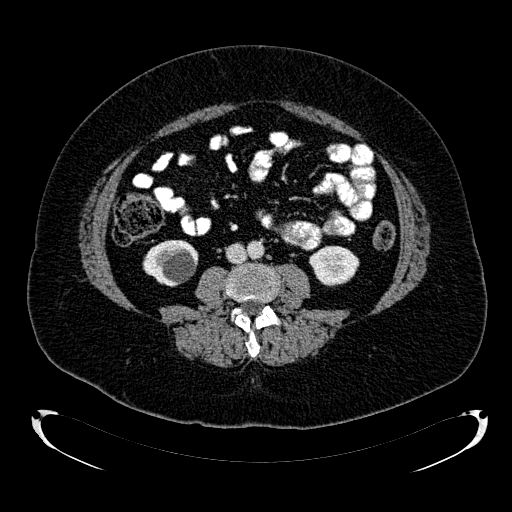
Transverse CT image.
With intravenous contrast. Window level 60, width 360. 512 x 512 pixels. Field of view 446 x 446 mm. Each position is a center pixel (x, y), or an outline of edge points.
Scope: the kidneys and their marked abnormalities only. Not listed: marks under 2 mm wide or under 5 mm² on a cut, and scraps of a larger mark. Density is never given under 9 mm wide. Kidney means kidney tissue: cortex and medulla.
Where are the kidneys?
Right kidney tissue: outline (170, 240) (182, 240) (191, 246) (198, 256) (198, 264) (195, 265) (194, 259) (189, 251) (186, 249) (183, 249) (174, 256) (169, 258) (164, 263) (163, 275) (169, 280) (177, 283) (176, 286) (164, 284) (149, 275) (143, 264) (144, 257) (151, 249) (161, 245) (165, 241); the slice crosses its lower pole. Left kidney tissue: outline (336, 246) (350, 250) (358, 258) (359, 265) (354, 277) (350, 280) (345, 282) (344, 284) (327, 286) (320, 282) (317, 278) (315, 271) (313, 270) (310, 264) (310, 257) (321, 248), cut through its lower pole.
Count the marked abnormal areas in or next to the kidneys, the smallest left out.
One.
- The right kidney has a focal abnormality of 31 mm, posteromedial part, outline (182, 249) (189, 250) (192, 254) (194, 258) (196, 272) (194, 276) (187, 281) (183, 283) (175, 283) (168, 280) (163, 276) (163, 264) (168, 258) (173, 256); about 10 HU inside, near water density.
No focal abnormality is marked in the left kidney on this image.